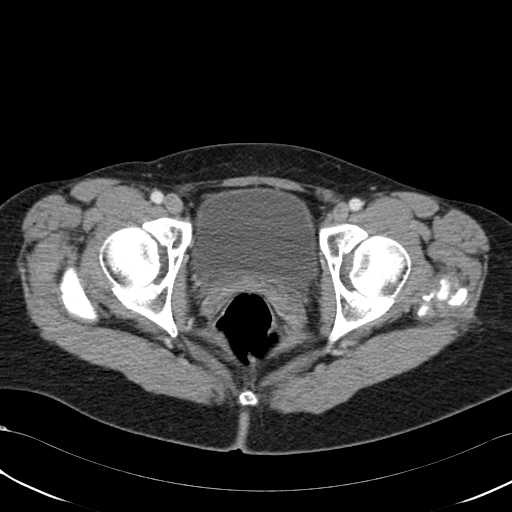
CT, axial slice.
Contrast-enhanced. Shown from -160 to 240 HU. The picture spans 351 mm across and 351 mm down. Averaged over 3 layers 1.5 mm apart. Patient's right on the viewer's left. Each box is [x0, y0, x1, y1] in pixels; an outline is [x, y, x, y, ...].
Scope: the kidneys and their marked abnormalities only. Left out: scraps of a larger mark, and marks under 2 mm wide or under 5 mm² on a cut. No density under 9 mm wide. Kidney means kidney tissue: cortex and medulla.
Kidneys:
The slice lies below the level of the kidneys, by about 17 cm; no kidney tissue is cut.